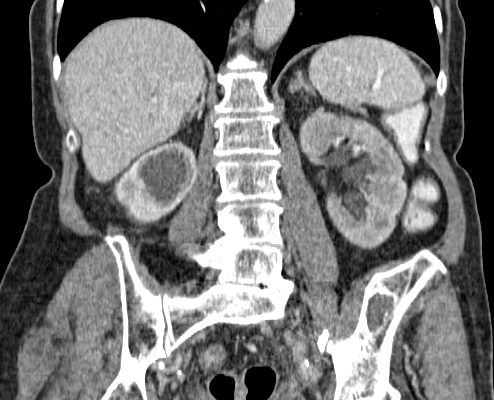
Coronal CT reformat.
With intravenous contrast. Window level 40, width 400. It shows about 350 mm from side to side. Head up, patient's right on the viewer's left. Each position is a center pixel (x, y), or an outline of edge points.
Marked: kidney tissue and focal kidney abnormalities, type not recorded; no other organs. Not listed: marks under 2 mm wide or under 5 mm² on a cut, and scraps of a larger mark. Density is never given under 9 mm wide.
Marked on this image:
Right kidney tissue: outline (174, 142) (181, 142) (185, 144) (194, 152) (196, 161) (196, 176) (194, 184) (180, 202) (178, 207) (173, 209) (157, 222) (145, 222) (143, 220) (138, 220) (131, 216) (124, 209) (124, 207) (121, 205) (119, 201) (120, 198) (117, 196) (117, 192) (115, 190) (121, 182) (120, 178) (132, 166) (134, 161) (137, 161) (143, 155) (165, 144) (172, 144). Left kidney tissue: outline (318, 108) (322, 108) (325, 112) (331, 112) (336, 116) (349, 116) (359, 121) (367, 121) (373, 125) (386, 138) (403, 163) (403, 179) (407, 185) (407, 196) (405, 198) (403, 209) (397, 215) (396, 226) (389, 239) (373, 250) (358, 248) (349, 243) (343, 237) (341, 232) (336, 228) (332, 222) (331, 217) (328, 214) (327, 201) (328, 197) (335, 195) (352, 214) (361, 214) (366, 204) (366, 184) (373, 174) (373, 165) (369, 162) (366, 156) (362, 156) (362, 148) (361, 146) (357, 150) (353, 144) (348, 144) (343, 140) (337, 140) (326, 152) (317, 157) (310, 157) (306, 154) (301, 145) (302, 125) (304, 121) (313, 112) (317, 111).
No lesion is recorded in the left kidney on this cut.